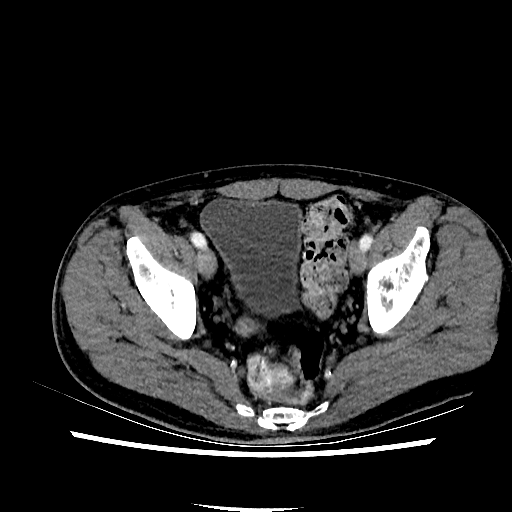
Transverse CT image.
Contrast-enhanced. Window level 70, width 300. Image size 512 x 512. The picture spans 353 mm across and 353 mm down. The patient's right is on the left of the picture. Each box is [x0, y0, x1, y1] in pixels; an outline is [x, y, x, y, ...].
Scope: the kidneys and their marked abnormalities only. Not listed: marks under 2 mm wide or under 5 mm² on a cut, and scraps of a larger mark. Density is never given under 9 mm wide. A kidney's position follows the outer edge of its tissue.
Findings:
The slice lies below the level of the kidneys, by about 14 cm; no kidney tissue is cut.